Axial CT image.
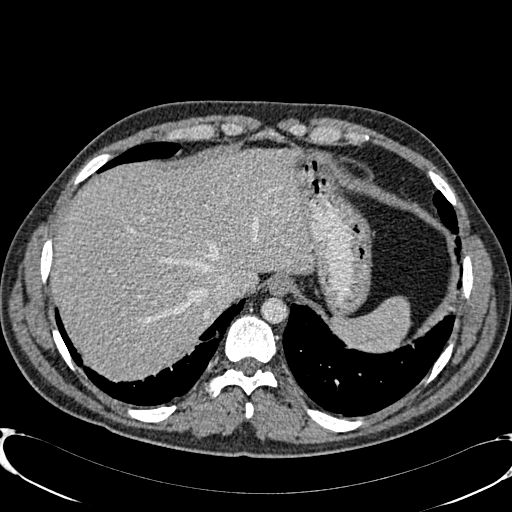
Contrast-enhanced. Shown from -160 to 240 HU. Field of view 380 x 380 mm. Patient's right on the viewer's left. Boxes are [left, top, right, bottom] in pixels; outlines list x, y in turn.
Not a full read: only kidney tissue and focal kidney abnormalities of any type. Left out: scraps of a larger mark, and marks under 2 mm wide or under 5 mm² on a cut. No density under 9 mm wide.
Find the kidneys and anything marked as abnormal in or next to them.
This slice is about 4 cm above the level of the kidneys and shows no kidney.